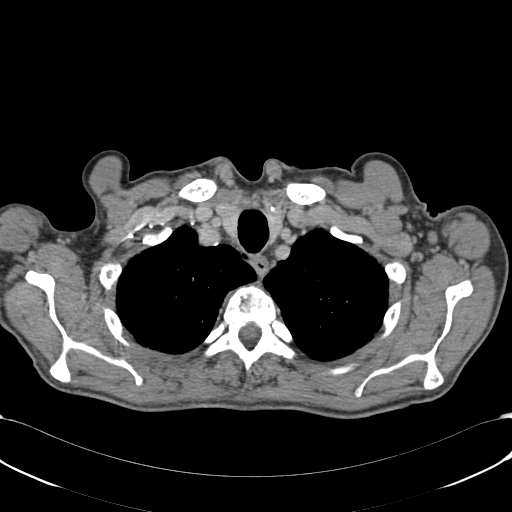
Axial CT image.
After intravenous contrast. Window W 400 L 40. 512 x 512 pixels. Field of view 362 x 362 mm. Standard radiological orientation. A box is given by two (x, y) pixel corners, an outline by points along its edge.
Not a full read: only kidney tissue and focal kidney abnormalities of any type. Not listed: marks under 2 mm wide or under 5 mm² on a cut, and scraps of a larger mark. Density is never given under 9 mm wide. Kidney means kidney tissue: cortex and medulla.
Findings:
This slice is about 26 cm above the level of the kidneys and shows no kidney.